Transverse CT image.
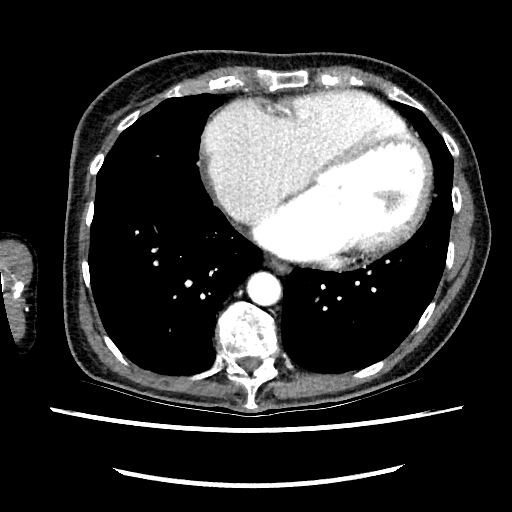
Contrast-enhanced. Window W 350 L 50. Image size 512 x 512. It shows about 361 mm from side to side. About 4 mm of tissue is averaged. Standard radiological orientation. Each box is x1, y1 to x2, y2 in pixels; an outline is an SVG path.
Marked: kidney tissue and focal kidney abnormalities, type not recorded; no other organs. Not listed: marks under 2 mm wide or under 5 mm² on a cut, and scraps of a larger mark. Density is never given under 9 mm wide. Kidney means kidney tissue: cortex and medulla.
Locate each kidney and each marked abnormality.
This slice is about 4 cm above the level of the kidneys and shows no kidney.